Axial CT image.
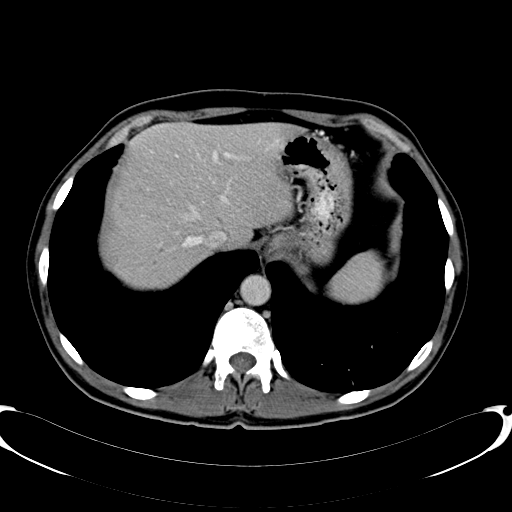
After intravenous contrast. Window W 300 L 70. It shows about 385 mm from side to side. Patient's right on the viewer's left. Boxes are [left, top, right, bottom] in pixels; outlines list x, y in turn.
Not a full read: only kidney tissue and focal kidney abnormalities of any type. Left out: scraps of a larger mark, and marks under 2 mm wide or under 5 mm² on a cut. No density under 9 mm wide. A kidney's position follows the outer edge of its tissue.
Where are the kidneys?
No kidney is on this slice, which lies roughly 3 cm above the level of the kidneys.
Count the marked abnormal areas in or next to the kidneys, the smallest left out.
None.